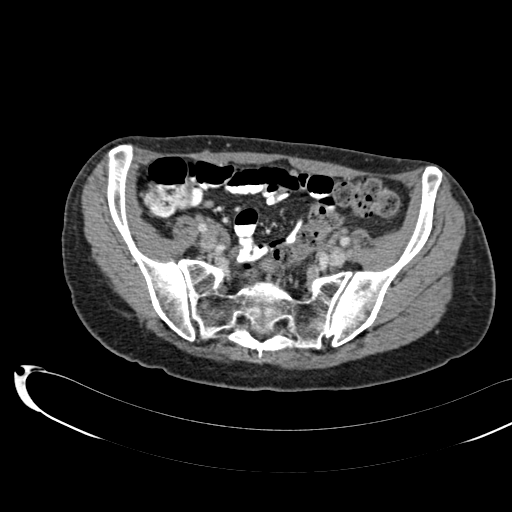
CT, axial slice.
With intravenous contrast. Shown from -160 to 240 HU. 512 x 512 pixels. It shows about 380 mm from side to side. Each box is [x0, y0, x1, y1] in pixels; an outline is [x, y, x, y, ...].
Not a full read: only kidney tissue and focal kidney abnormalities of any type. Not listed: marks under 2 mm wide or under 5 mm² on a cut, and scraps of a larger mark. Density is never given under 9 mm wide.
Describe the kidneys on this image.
This slice is about 11 cm below the level of the kidneys and shows no kidney.